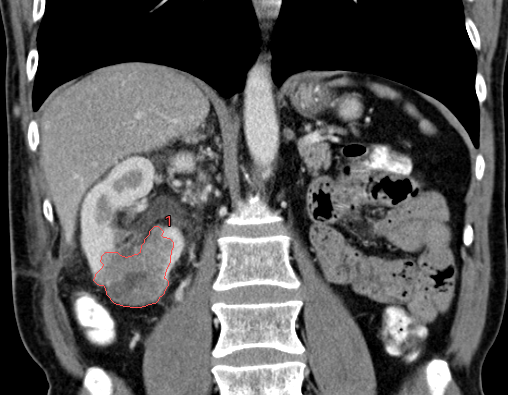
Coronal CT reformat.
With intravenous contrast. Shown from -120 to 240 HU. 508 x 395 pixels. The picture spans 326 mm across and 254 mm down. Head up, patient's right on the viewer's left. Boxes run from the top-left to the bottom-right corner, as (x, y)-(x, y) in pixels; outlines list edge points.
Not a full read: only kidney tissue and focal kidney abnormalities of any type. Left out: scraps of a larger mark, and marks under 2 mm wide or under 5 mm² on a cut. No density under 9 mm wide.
Right kidney tissue: in three parts, outline (134, 156) (148, 159) (154, 166) (155, 173) (153, 176) (152, 190) (144, 196) (135, 200) (128, 210) (122, 211) (118, 215) (118, 222) (116, 218) (114, 220) (114, 225) (116, 227) (118, 226) (117, 244) (119, 246) (129, 246) (133, 248) (143, 249) (139, 256) (129, 259) (121, 258) (117, 254) (105, 255) (103, 261) (106, 264) (96, 276) (93, 272) (89, 257) (82, 243) (82, 211) (84, 203) (89, 191) (93, 187) (116, 167), outline (165, 227) (174, 227) (177, 229) (180, 234) (183, 235) (183, 251) (179, 255) (172, 270) (170, 272) (168, 280) (164, 280) (163, 275) (169, 261) (168, 259) (172, 245) (171, 242) (169, 240) (165, 240) (160, 237) (160, 234) (162, 232) (161, 229) and outline (178, 154) (189, 154) (193, 158) (194, 166) (192, 170) (190, 171) (179, 171) (176, 170) (173, 167) (172, 159) (175, 155). The left kidney is not seen on this cut.
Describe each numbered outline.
1. Focal abnormality of the right kidney, 55 x 45 mm, average density 60 HU, hypodense to the adjacent parenchyma (150 HU).